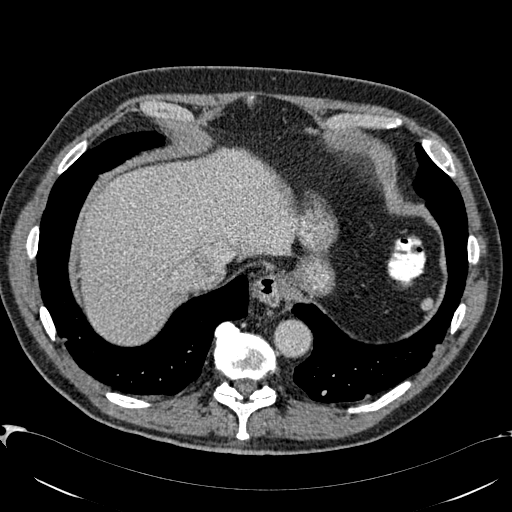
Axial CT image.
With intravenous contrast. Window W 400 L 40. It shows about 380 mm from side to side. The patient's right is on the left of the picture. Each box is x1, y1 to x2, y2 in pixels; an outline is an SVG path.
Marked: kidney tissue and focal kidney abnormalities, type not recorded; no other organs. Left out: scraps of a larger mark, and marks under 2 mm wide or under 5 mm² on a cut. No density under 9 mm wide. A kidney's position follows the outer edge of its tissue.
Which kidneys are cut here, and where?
No kidney is on this slice, which lies about 5 cm above the level of the kidney.
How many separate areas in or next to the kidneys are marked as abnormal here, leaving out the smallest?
None.